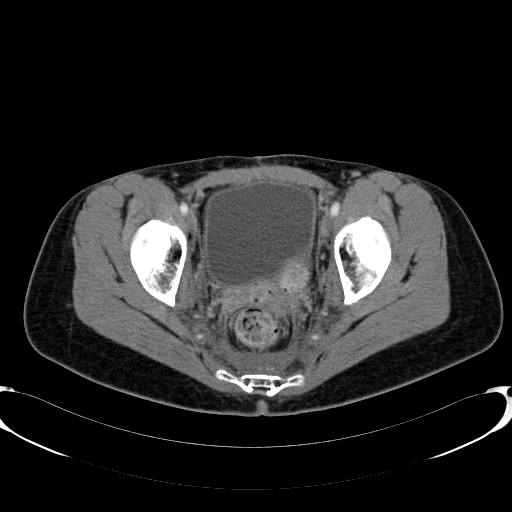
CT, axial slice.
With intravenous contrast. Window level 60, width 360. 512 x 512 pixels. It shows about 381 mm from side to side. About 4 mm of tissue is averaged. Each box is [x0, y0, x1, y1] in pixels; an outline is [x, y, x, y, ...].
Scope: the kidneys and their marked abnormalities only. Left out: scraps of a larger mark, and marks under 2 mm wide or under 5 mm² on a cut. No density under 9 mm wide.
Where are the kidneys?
No kidney is on this slice, which lies about 13 cm below the level of the kidneys.
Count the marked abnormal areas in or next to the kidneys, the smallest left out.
None.